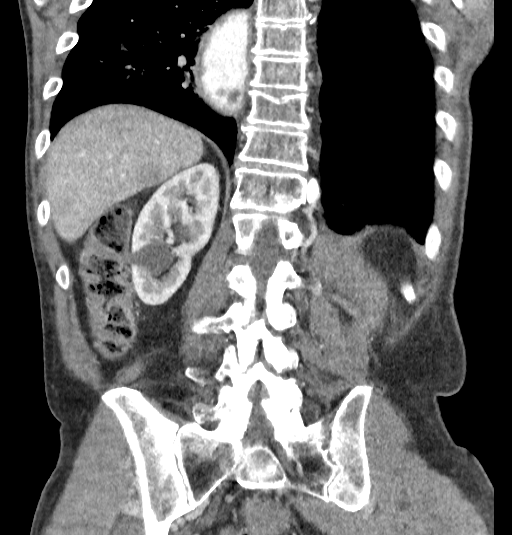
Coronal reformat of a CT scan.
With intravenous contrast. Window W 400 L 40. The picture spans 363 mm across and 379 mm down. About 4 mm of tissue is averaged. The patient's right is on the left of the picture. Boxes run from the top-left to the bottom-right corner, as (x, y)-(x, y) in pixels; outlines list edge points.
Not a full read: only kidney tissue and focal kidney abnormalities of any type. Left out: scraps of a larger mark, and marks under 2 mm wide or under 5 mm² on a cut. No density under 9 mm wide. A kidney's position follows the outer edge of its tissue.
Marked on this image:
Right kidney tissue: outline (201, 162) (208, 162) (213, 166) (219, 180) (218, 207) (213, 223) (212, 232) (205, 246) (191, 258) (190, 268) (188, 270) (187, 276) (178, 290) (165, 303) (157, 306) (148, 305) (142, 301) (135, 290) (132, 265) (146, 268) (148, 271) (152, 273) (151, 275) (156, 279) (160, 280) (164, 278) (169, 274) (169, 269) (173, 263) (173, 259) (178, 257) (178, 252) (185, 239) (185, 236) (183, 232) (182, 222) (179, 219) (174, 219) (171, 222) (169, 228) (164, 229) (158, 238) (154, 237) (147, 245) (138, 251) (136, 257) (132, 258) (133, 232) (135, 226) (145, 205) (167, 180) (185, 169). The left kidney is not seen on this cut.
3.2 x 3.1 cm focal abnormality of the right kidney, lateral part, outline (153, 237) (162, 237) (165, 240) (167, 240) (170, 244) (173, 245) (174, 251) (177, 254) (177, 257) (173, 259) (170, 267) (167, 269) (169, 271) (169, 275) (164, 277) (162, 280) (153, 278) (151, 276) (152, 274) (149, 271) (147, 271) (144, 268) (138, 267) (132, 263) (132, 259) (136, 256) (136, 252) (146, 245); average density 15 HU, hypodense to the adjacent parenchyma (115 HU).